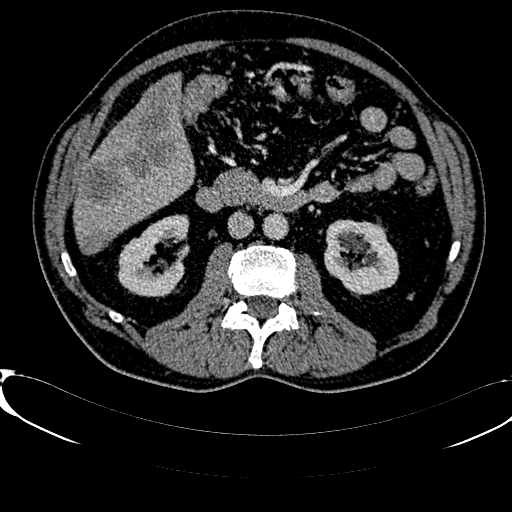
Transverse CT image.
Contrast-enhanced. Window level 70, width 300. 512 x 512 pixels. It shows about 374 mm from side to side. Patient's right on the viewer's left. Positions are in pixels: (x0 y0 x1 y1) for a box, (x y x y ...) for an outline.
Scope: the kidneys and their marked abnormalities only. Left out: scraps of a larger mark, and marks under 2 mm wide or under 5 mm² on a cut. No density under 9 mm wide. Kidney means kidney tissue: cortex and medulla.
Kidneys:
Right kidney tissue: in two parts, outline (174 215 182 215 188 219 188 233 186 234 185 240 177 241 174 238 172 238 171 240 158 242 155 246 155 253 153 253 151 257 145 262 144 266 145 269 151 272 153 275 158 275 161 274 167 267 169 267 175 261 181 259 183 264 183 274 181 279 179 280 177 290 164 297 144 296 143 294 131 292 119 281 119 260 123 249 131 241 140 237 149 226 154 225 159 220 167 218 168 216) and (177 242 190 259). The left renal parenchyma is at (322 218 401 296).
Marked area at the sinus of the left kidney, at (345 237 355 244); only its edge is cut here; lesion or part of the collecting system, not told apart.
No abnormality is recorded in the right kidney on this cut.